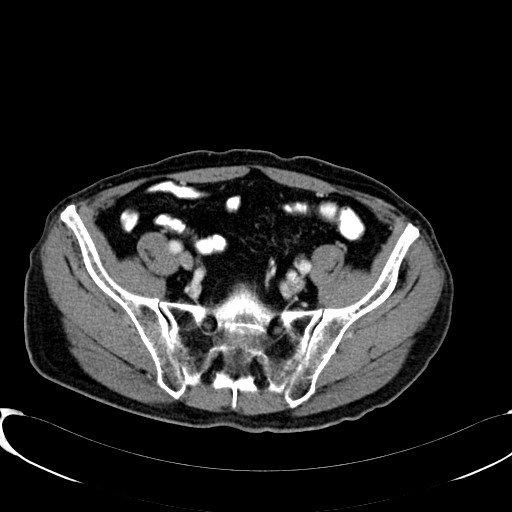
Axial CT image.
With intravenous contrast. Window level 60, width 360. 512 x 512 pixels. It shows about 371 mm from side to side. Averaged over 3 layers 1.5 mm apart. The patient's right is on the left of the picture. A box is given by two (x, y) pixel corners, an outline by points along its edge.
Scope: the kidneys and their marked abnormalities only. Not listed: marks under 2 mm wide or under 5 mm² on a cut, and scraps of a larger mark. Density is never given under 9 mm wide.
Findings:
The slice lies below the level of the kidneys, by about 11 cm; no kidney tissue is cut.